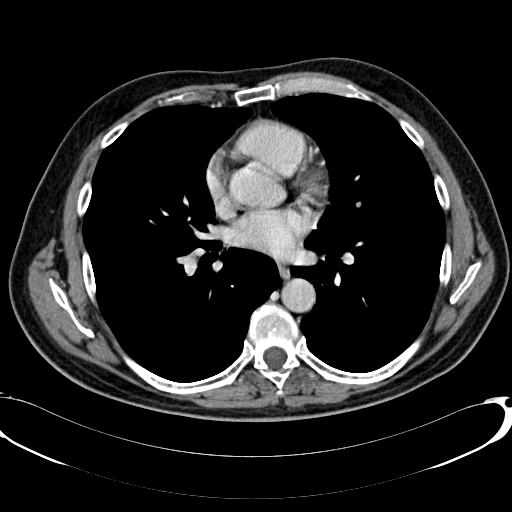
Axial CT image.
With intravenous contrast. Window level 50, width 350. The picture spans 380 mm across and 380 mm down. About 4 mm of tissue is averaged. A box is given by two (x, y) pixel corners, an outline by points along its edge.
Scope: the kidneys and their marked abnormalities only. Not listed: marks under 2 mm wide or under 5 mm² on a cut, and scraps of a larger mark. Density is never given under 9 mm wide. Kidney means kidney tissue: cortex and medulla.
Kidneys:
This slice is roughly 10 cm above the level of the kidneys and shows no kidney.